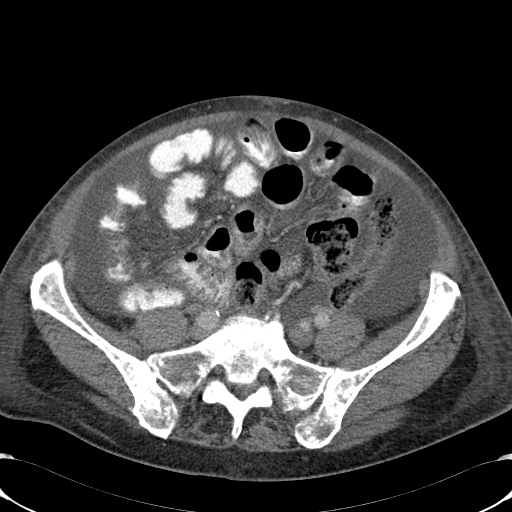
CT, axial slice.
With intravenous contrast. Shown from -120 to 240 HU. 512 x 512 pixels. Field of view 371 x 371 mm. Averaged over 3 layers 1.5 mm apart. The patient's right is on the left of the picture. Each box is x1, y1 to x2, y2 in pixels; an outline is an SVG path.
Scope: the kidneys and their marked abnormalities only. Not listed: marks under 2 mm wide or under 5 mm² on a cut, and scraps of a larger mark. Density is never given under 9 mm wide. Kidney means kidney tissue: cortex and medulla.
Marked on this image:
This slice is about 5 cm below the level of the kidneys and shows no kidney.